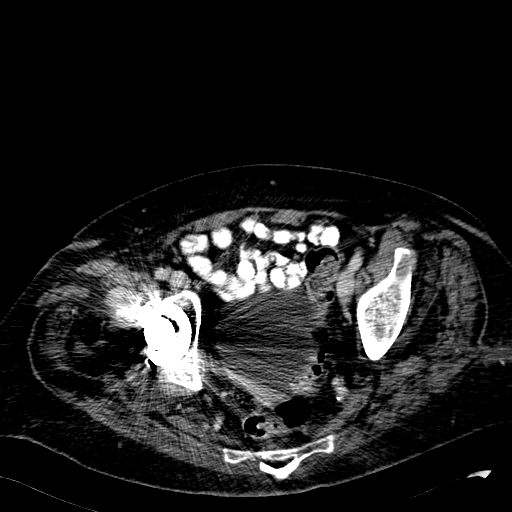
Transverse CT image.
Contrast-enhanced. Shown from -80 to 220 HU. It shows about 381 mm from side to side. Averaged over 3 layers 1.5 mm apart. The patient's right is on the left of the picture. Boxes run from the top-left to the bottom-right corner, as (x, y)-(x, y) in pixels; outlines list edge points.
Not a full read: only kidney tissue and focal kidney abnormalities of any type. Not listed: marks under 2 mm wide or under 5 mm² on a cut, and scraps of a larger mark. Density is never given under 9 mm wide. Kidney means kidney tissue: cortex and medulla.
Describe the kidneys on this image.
The slice lies below the level of the kidneys, by about 11 cm; no kidney tissue is cut.